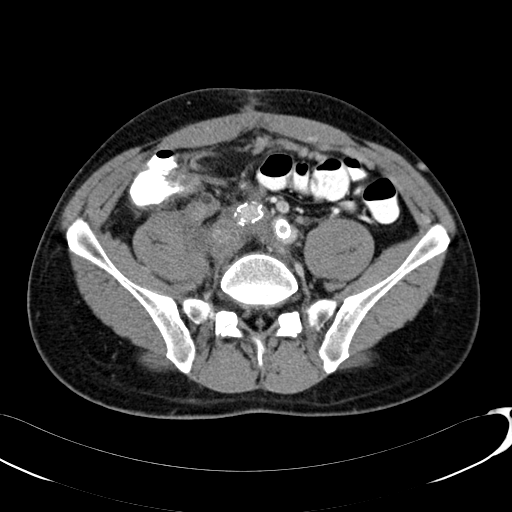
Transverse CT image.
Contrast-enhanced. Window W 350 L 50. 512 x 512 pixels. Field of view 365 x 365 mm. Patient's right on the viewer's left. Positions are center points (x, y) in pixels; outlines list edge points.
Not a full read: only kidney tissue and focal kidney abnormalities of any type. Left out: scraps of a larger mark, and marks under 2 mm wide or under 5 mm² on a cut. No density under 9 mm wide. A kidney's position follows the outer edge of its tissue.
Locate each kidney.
This slice is about 7 cm below the level of the kidneys and shows no kidney.
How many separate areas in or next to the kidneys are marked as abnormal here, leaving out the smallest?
None.